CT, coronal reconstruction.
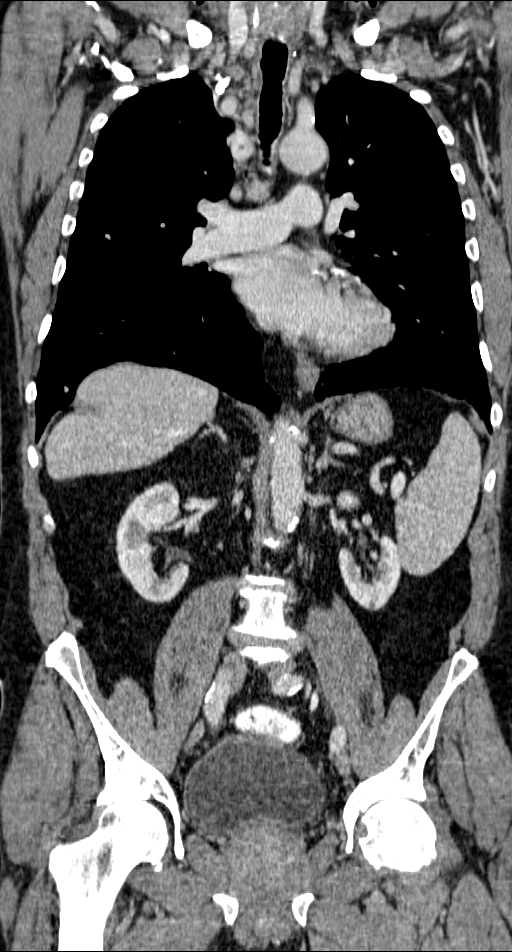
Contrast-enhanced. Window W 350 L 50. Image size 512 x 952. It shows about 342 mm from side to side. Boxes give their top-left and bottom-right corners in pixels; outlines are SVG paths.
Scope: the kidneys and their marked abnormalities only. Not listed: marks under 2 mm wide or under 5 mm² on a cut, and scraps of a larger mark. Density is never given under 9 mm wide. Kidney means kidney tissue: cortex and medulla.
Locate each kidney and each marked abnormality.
Right kidney x1=115 y1=481 x2=191 y2=604. Left kidney tissue: in two parts, x1=336 y1=490 x2=359 y2=510 and outline M384 535H388L392 539L398 552L400 559V579L398 581L397 588L394 594L386 603L385 606L382 609L374 611L376 606L374 604H372L370 606L371 609L369 610L362 608L353 599L347 590V587L341 577L338 555L343 550H348L361 569L362 578L367 582H370L373 580L374 573L379 564L380 543Z.
Abnormality of the left kidney, at x1=369 y1=603 x2=377 y2=610; under 5 mm on this cut.
The right kidney shows no marked abnormality here.